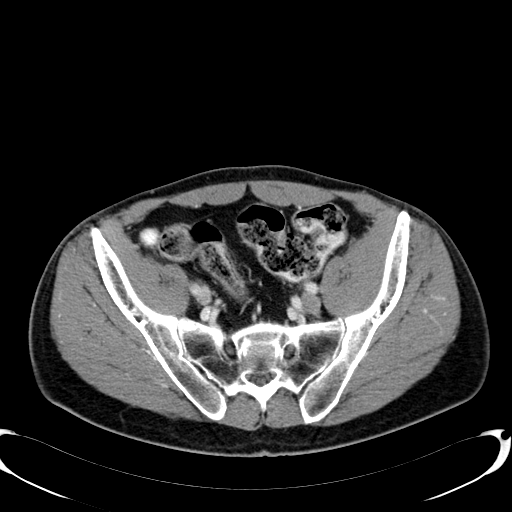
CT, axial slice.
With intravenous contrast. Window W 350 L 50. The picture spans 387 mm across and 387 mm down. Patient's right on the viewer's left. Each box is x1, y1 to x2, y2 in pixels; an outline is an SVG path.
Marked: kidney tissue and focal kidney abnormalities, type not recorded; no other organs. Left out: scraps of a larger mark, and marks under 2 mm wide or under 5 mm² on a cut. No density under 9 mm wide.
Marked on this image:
The slice lies below the level of the kidney, by about 15 cm; no kidney tissue is cut.